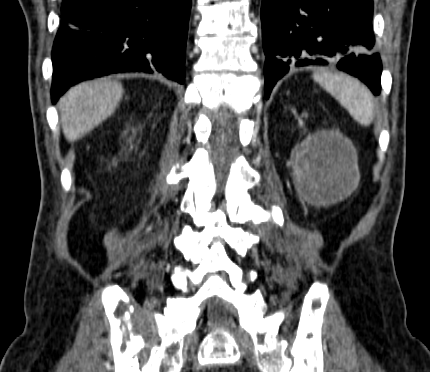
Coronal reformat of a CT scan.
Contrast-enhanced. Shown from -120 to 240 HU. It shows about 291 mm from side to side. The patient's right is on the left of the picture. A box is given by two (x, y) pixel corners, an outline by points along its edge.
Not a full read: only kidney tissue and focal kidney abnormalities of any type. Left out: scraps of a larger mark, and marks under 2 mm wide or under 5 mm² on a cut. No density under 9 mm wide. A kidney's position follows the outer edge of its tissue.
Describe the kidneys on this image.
No right kidney on this image. No left kidney tissue is outlined on this cut, only the lesion.
- Lesion of the left kidney, 52 x 50 mm, outline (321, 131) (335, 131) (337, 133) (342, 133) (355, 145) (355, 149) (358, 153) (357, 160) (359, 164) (359, 184) (346, 199) (335, 204) (329, 204) (327, 206) (315, 206) (313, 204) (303, 201) (300, 196) (300, 192) (293, 182) (295, 180) (295, 178) (292, 171) (293, 170) (289, 166) (289, 160) (291, 158) (292, 151) (297, 144) (299, 144) (305, 139) (309, 139) (313, 133) (319, 133); attenuation near 35 HU.